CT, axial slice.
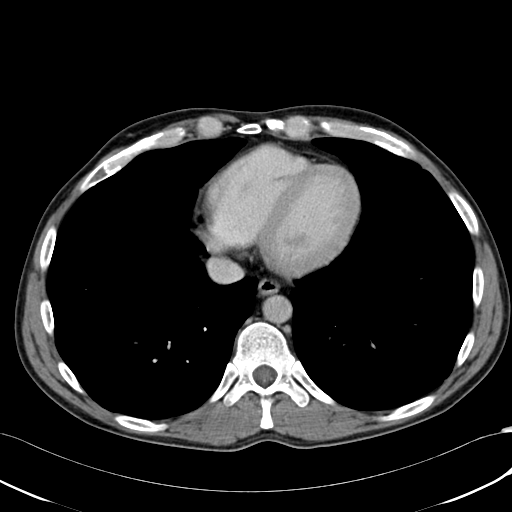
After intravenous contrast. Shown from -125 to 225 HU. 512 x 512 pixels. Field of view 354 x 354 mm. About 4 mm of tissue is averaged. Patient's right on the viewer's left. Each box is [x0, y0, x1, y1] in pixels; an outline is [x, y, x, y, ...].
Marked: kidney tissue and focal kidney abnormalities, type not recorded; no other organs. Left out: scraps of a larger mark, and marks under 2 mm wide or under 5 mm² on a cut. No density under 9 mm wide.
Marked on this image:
No kidney is on this slice, which lies roughly 8 cm above the level of the kidneys.